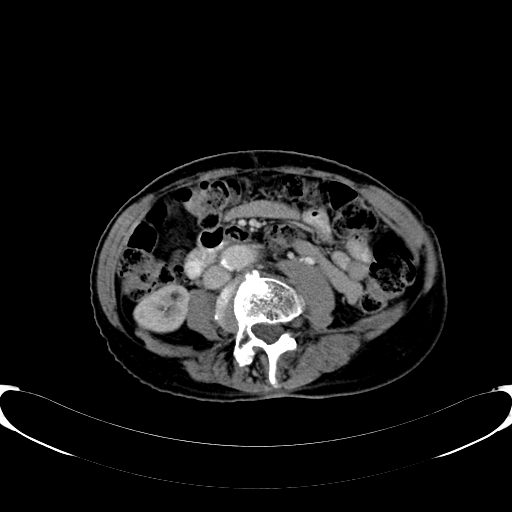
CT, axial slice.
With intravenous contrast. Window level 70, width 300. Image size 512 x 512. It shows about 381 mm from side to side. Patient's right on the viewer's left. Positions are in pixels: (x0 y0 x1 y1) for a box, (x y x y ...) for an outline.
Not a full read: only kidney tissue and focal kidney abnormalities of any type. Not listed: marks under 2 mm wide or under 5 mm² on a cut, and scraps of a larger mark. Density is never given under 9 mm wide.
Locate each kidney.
Right kidney tissue: (132 283 191 335), at the level of its lower pole. The left kidney is not seen on this cut.
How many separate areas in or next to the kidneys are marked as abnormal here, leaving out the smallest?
One.
- Focal lesion of the right kidney, anteromedial part, 7 by 6 mm, at (169 291 181 301).